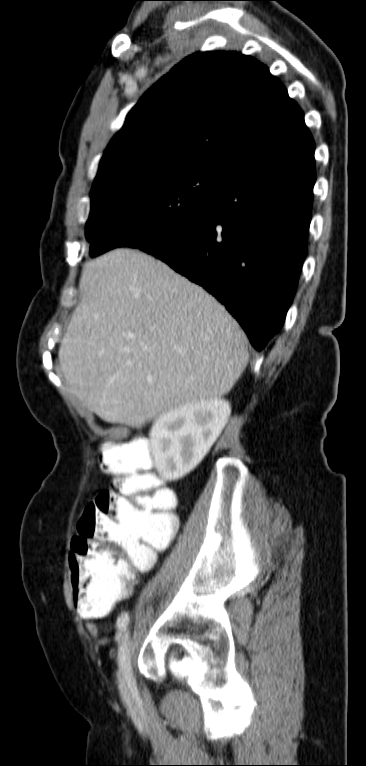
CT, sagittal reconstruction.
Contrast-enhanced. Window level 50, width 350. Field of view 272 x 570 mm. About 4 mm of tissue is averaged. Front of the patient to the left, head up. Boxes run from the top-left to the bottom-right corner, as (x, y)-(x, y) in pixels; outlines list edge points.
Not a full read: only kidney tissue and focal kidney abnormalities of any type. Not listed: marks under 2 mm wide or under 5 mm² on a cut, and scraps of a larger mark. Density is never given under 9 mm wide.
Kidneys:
Right kidney tissue: (149, 397)-(233, 482).
The right kidney shows no marked abnormality here.